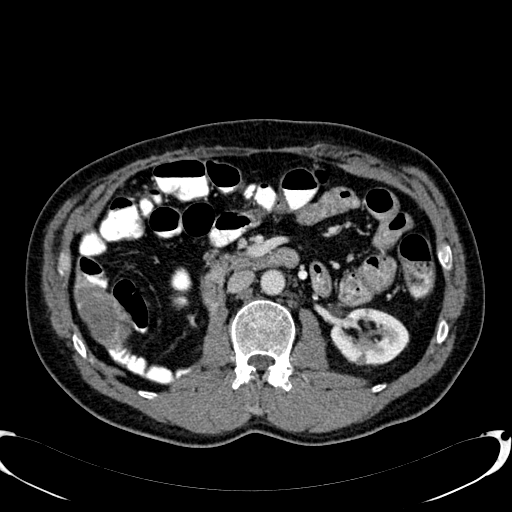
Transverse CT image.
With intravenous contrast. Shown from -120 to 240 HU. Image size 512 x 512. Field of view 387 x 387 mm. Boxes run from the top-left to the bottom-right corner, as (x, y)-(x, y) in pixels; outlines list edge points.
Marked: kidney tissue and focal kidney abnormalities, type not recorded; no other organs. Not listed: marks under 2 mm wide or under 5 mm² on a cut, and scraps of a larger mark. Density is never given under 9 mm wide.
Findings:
There is no right kidney. Left kidney tissue: outline (361, 308) (366, 309) (365, 311) (367, 313) (369, 312) (368, 309) (373, 309) (385, 312) (386, 314) (393, 316) (395, 319) (397, 319) (404, 325) (408, 332) (409, 341) (404, 351) (400, 355) (395, 357) (393, 360) (389, 361) (388, 363) (366, 364) (367, 359) (364, 353) (362, 354) (356, 361) (351, 361) (347, 357) (345, 357) (343, 353) (333, 343) (331, 332) (332, 328) (335, 325) (343, 326) (340, 327) (344, 328) (343, 330) (348, 335) (351, 336) (353, 339) (360, 340) (364, 343) (379, 340) (381, 338) (381, 334) (378, 332) (376, 326) (371, 321) (358, 320) (355, 322) (348, 319) (353, 311); the slice crosses its lower pole.
The left kidney has a focal lesion of 1.0 x 0.7 cm, posteromedial part, at (354, 352)-(368, 365).
Left renal focal lesion, at (364, 308)-(370, 314); smaller than 5 mm in this plane.